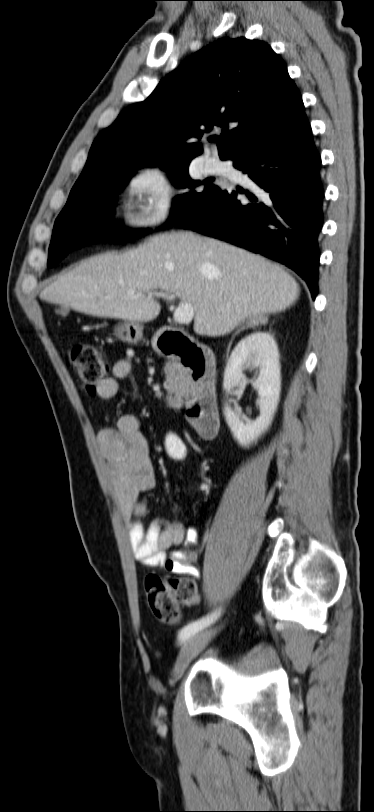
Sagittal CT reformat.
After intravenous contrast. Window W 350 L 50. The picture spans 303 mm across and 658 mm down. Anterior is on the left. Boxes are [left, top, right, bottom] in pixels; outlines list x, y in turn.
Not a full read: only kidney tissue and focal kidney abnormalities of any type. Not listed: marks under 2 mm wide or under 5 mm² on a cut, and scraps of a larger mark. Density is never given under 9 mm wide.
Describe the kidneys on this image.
Right kidney tissue: outline [256, 331, 267, 332, 271, 336, 276, 345, 280, 368, 281, 390, 275, 413, 268, 427, 254, 441, 250, 444, 243, 445, 236, 440, 234, 434, 230, 429, 228, 422, 226, 420, 224, 402, 229, 402, 229, 405, 232, 410, 247, 424, 252, 423, 259, 416, 258, 396, 251, 387, 251, 384, 255, 374, 260, 368, 261, 362, 257, 361, 253, 366, 251, 366, 245, 372, 240, 382, 232, 390, 229, 390, 226, 392, 224, 388, 224, 375, 228, 360, 236, 346, 245, 338, 252, 335].
No focal abnormality is marked in the right kidney on this image.